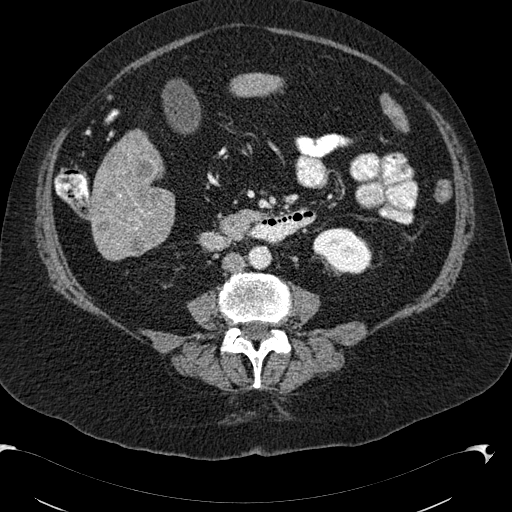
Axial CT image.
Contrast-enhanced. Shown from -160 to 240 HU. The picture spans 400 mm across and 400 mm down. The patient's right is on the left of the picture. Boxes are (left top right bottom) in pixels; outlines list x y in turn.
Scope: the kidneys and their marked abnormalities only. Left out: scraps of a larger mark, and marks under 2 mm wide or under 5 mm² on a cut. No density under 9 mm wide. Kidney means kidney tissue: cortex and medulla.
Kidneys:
No right kidney on this image. The left renal parenchyma is at (312 227 373 275), at the level of its lower pole.
The left kidney shows no marked focal abnormality here.